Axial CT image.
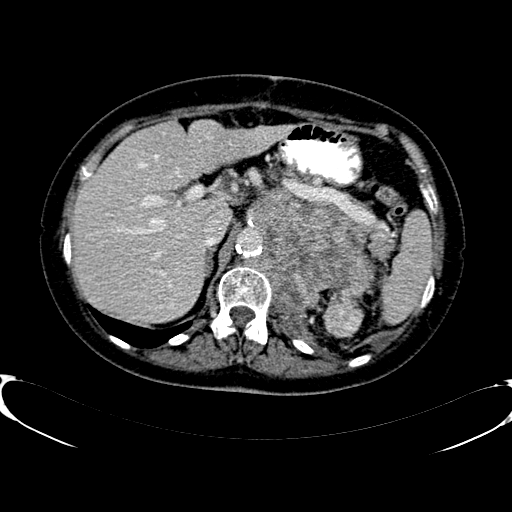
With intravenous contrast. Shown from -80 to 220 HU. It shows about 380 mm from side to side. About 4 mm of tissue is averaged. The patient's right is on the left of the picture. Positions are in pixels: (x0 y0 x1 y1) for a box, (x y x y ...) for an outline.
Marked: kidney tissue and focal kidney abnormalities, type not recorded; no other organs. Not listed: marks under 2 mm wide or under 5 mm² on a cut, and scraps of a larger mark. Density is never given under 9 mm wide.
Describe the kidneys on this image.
This slice is about 3 cm above the level of the kidney and shows no kidney.